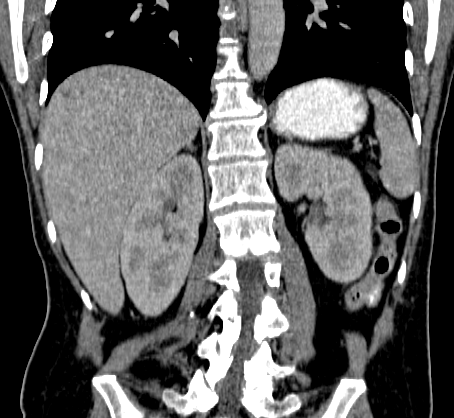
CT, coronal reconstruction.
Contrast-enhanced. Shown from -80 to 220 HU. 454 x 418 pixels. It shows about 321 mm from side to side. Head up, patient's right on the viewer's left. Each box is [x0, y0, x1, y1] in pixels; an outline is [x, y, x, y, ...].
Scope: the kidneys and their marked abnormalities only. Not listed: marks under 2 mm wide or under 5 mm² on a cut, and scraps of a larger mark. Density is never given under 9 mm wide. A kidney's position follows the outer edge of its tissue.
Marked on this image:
Right kidney tissue: outline [177, 155, 191, 155, 199, 165, 202, 172, 204, 185, 204, 214, 198, 226, 197, 246, 192, 256, 188, 272, 180, 290, 170, 305, 161, 313, 160, 316, 144, 316, 143, 313, 136, 307, 132, 298, 129, 295, 129, 292, 127, 290, 126, 279, 122, 271, 121, 250, 124, 237, 125, 223, 142, 191, 155, 177, 156, 174, 170, 163]. Left kidney tissue: outline [284, 146, 302, 146, 313, 151, 316, 151, 321, 155, 331, 155, 333, 157, 338, 157, 340, 159, 348, 159, 354, 164, 356, 170, 362, 178, 362, 181, 368, 192, 372, 206, 372, 255, 369, 265, 365, 272, 355, 282, 350, 282, 348, 284, 339, 284, 337, 282, 332, 282, 317, 265, 316, 261, 310, 252, 305, 234, 310, 227, 312, 225, 317, 225, 319, 227, 329, 227, 331, 225, 324, 190, 321, 183, 318, 180, 313, 180, 310, 183, 307, 191, 296, 201, 289, 202, 282, 197, 276, 182, 274, 172, 274, 159, 277, 151].
No focal abnormality is marked in either kidney on this image.